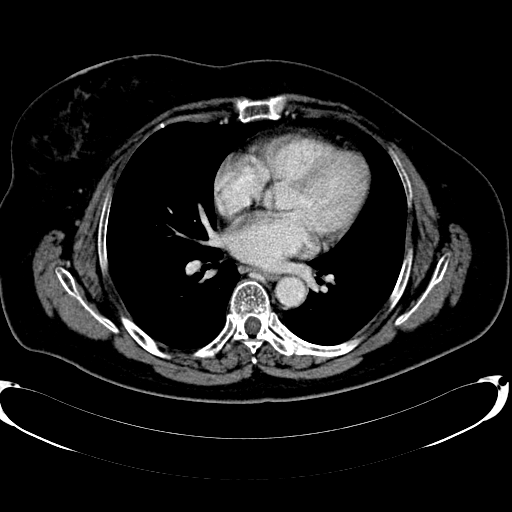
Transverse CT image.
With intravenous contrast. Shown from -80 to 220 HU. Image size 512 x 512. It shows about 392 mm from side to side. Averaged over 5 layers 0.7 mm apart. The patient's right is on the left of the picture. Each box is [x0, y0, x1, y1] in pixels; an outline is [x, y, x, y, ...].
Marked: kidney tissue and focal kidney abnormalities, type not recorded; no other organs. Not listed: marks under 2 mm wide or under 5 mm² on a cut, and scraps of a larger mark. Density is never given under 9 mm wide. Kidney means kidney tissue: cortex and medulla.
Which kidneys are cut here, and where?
No kidney is on this slice, which lies about 11 cm above the level of the kidneys.
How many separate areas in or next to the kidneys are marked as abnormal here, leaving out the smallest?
None.